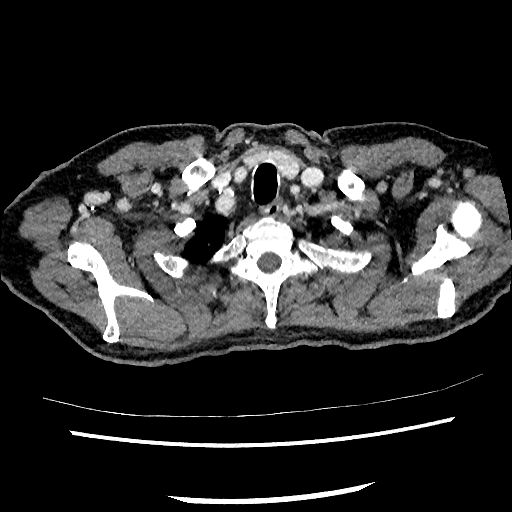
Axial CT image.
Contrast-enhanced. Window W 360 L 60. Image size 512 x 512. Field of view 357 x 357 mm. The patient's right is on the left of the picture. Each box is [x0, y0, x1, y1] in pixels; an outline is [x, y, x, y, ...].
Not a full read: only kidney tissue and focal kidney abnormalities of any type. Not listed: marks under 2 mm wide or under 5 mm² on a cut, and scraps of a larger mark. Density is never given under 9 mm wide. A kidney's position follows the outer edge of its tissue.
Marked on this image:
The slice lies above the level of the kidneys, by about 24 cm; no kidney tissue is cut.